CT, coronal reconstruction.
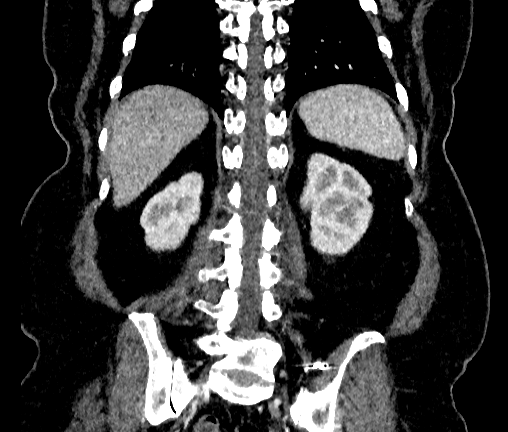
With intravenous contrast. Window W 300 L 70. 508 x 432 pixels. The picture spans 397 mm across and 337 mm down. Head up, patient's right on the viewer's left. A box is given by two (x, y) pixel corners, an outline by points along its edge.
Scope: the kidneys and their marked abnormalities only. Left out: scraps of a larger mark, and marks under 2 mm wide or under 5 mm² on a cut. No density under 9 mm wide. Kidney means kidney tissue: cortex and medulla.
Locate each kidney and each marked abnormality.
Right kidney tissue: outline (190, 172) (195, 172) (200, 175) (202, 179) (200, 213) (198, 215) (197, 220) (188, 229) (186, 236) (177, 248) (156, 249) (150, 247) (146, 243) (146, 235) (141, 225) (141, 216) (143, 210) (153, 196) (173, 182) (180, 180) (184, 175). Left kidney tissue: outline (314, 154) (324, 154) (340, 162) (344, 162) (346, 164) (351, 165) (362, 175) (371, 187) (370, 202) (372, 205) (372, 218) (369, 223) (368, 229) (351, 251) (346, 254) (342, 254) (338, 257) (327, 257) (313, 245) (311, 238) (311, 212) (302, 207) (302, 195) (305, 190) (308, 178) (308, 161).
No focal abnormality is marked in either kidney on this image.